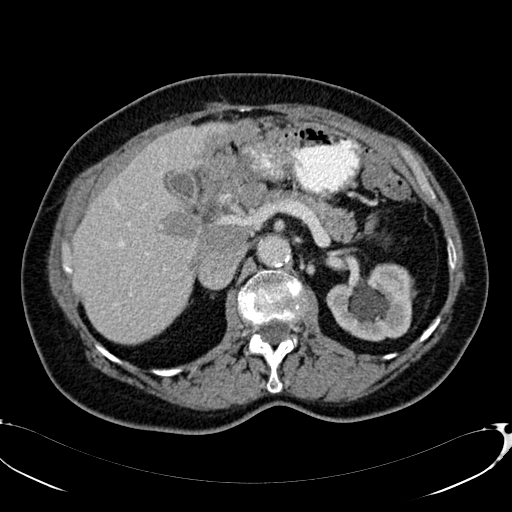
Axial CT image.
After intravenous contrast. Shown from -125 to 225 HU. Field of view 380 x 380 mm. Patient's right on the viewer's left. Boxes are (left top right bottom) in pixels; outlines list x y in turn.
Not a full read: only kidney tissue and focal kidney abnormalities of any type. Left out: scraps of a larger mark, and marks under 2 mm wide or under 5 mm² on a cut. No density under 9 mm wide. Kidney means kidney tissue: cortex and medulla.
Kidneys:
No right kidney on this image. Left kidney tissue: outline (387 263 395 263 400 265 408 272 410 278 410 295 412 298 412 324 410 328 400 337 386 337 380 342 363 340 344 331 334 320 334 314 329 310 327 305 327 295 331 290 340 284 350 286 354 289 354 295 350 298 348 309 355 321 358 323 372 323 384 320 388 313 388 301 378 289 370 285 369 276 376 266 381 266).
The left kidney shows no marked focal lesion here.